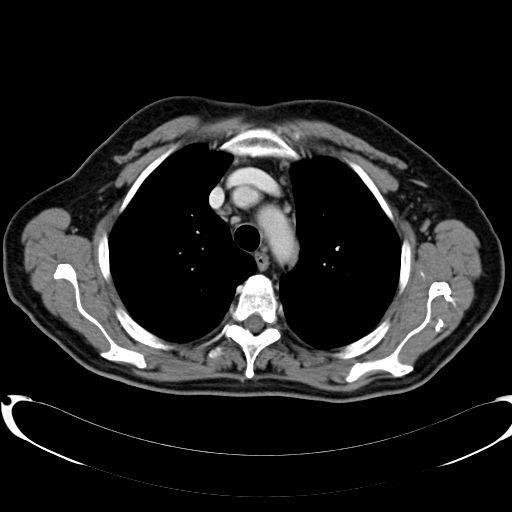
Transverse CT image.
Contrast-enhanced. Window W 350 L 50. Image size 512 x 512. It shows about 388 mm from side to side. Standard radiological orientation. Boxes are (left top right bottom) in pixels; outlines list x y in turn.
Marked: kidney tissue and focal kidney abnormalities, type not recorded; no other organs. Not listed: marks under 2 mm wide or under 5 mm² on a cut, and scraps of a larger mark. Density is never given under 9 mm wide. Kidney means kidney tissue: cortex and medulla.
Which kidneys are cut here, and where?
The slice lies above the level of the kidneys, by about 23 cm; no kidney tissue is cut.
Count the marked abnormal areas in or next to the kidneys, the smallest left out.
None.